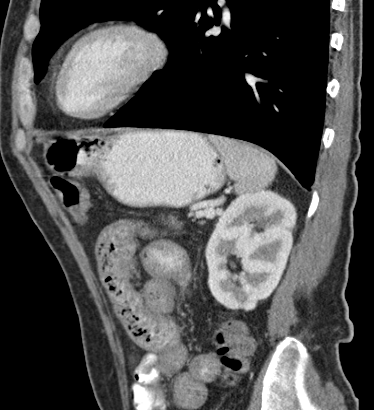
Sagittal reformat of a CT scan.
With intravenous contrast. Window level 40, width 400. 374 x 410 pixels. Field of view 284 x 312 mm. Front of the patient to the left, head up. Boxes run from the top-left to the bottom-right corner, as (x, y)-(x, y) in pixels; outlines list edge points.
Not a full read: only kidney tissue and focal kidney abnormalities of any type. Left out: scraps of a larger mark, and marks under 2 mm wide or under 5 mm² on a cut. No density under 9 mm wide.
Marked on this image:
The left renal parenchyma is at (204, 188)-(299, 313).
Left renal focal abnormality, at (286, 227)-(293, 233); smaller than 5 mm in this plane.